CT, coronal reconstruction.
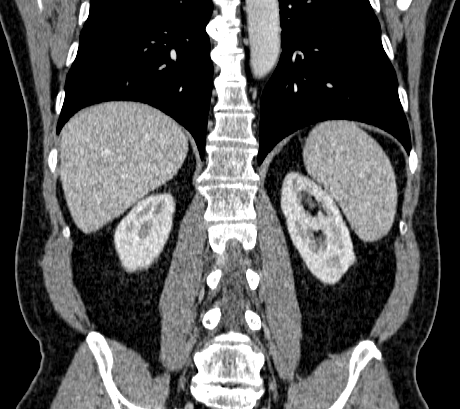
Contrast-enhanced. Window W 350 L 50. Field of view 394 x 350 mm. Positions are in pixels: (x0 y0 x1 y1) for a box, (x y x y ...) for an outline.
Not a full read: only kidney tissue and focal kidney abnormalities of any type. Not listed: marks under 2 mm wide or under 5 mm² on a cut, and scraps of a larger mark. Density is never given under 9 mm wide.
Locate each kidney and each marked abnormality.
The right renal parenchyma is at (112 191 176 270). Left kidney (279 170 357 284).
No focal abnormality is marked in the right kidney on this image.